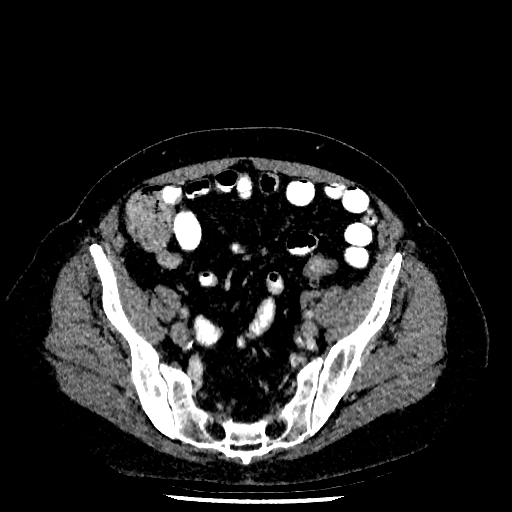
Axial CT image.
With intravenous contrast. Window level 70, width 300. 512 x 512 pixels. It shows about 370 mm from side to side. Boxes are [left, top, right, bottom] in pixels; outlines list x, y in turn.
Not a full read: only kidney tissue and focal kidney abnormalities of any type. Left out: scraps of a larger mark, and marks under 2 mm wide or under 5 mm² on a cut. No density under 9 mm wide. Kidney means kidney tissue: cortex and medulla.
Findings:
This slice is about 7 cm below the level of the kidneys and shows no kidney.